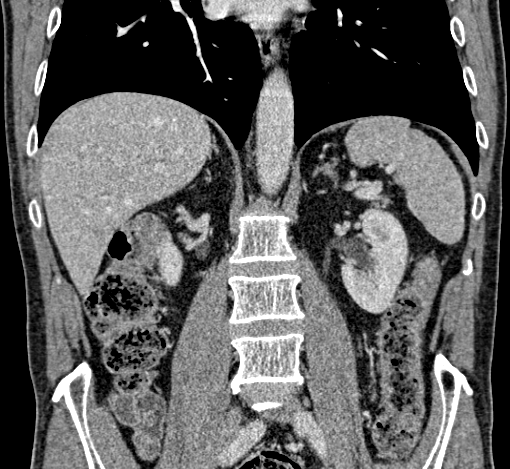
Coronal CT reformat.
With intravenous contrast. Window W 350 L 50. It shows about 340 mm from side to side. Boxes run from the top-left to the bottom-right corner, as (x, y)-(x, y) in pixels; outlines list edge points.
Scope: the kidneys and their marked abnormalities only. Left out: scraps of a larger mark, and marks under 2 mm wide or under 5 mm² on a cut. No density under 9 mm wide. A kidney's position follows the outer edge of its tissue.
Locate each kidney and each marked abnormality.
Right kidney tissue: outline (161, 234) (164, 234) (174, 243) (174, 245) (178, 249) (178, 251) (181, 255) (180, 279) (177, 284) (173, 287) (170, 287) (165, 283) (162, 279) (162, 274) (160, 272) (159, 246). Left kidney tissue: outline (370, 208) (378, 208) (382, 211) (387, 211) (395, 217) (404, 231) (407, 246) (407, 260) (405, 272) (394, 296) (394, 302) (388, 309) (379, 314) (370, 314) (358, 306) (346, 290) (342, 278) (342, 267) (344, 263) (366, 263) (368, 261) (365, 256) (370, 251) (370, 250) (369, 243) (364, 233) (363, 214) (366, 210).
No focal abnormality is marked in either kidney on this image.